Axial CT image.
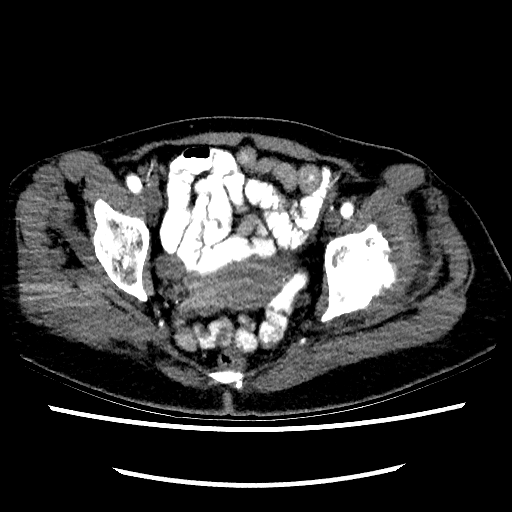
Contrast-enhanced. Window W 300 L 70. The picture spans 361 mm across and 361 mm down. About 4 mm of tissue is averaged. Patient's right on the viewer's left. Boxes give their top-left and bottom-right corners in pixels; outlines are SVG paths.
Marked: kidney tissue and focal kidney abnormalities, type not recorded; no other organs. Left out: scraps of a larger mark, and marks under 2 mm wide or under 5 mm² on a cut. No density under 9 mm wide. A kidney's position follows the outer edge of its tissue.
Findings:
This slice is roughly 12 cm below the level of the kidneys and shows no kidney.